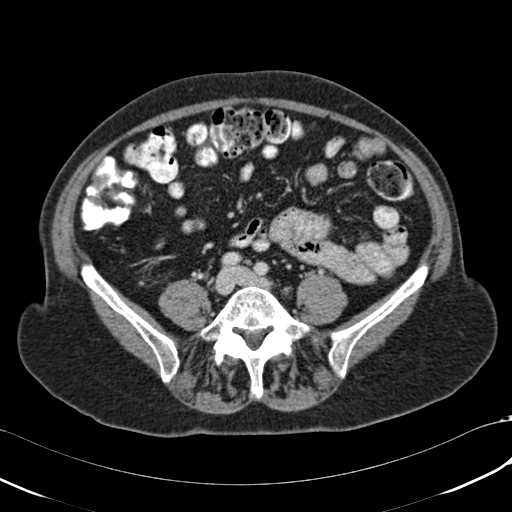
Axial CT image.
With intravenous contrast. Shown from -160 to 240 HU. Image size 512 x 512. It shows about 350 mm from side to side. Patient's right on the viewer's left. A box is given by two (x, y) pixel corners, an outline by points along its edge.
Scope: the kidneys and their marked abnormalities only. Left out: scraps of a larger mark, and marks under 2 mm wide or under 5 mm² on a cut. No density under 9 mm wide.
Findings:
No kidney is on this slice, which lies roughly 3 cm below the level of the kidneys.